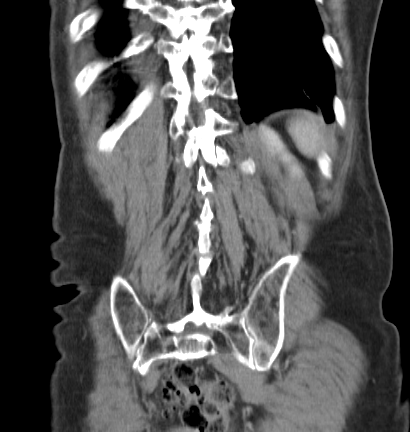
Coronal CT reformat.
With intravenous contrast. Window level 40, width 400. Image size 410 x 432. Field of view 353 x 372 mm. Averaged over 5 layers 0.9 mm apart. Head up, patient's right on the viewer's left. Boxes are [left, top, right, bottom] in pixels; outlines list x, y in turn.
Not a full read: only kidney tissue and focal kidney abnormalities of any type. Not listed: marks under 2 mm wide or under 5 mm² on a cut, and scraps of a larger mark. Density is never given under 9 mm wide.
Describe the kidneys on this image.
The right kidney is not seen on this cut. Left kidney [259, 125, 301, 176].